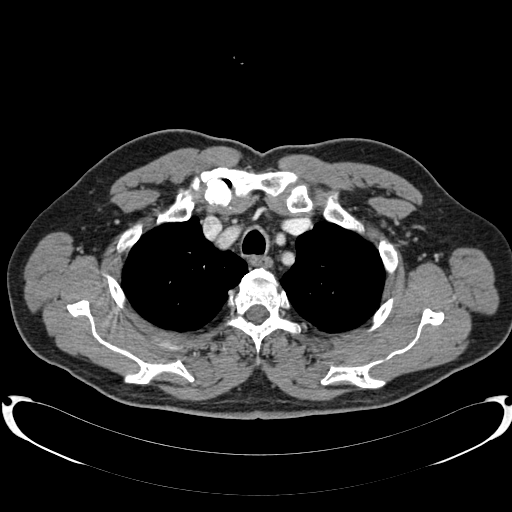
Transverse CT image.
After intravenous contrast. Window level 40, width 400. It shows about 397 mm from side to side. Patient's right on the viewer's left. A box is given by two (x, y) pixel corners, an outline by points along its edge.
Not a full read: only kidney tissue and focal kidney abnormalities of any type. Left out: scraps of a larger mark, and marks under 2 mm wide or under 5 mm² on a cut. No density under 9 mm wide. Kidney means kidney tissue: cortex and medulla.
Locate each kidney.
The slice lies above the level of the kidneys, by roughly 24 cm; no kidney tissue is cut.
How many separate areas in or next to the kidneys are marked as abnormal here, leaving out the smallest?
None.